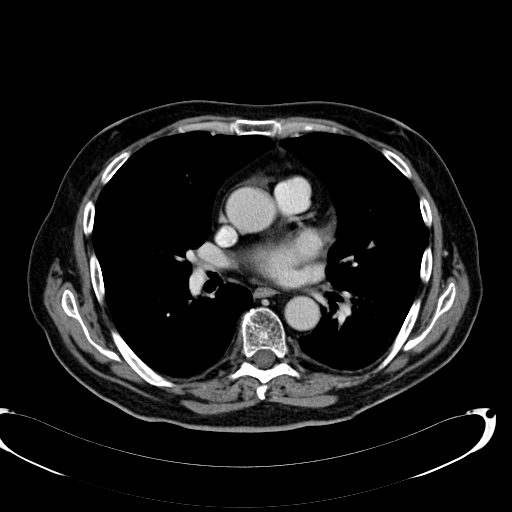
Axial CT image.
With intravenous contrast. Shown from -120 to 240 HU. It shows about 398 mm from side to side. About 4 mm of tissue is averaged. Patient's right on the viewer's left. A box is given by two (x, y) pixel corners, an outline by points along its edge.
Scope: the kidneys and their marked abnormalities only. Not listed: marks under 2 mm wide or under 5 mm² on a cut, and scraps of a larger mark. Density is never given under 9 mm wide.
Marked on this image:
This slice is roughly 13 cm above the level of the kidneys and shows no kidney.